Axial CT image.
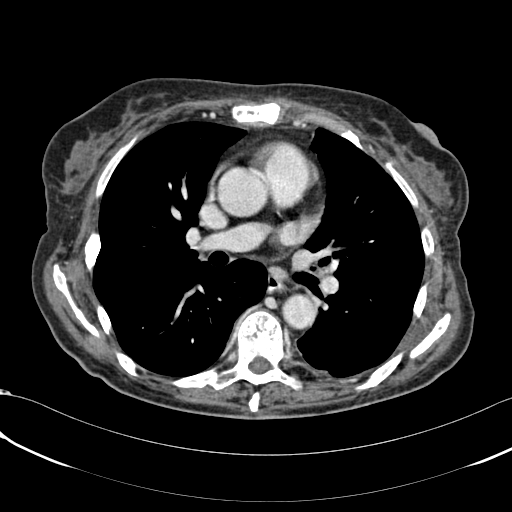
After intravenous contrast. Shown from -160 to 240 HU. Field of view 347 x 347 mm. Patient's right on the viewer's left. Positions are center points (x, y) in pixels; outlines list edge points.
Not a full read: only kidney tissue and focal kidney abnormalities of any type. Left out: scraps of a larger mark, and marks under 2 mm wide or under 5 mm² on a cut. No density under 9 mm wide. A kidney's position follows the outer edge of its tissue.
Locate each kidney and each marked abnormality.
The slice lies above the level of the kidneys, by about 10 cm; no kidney tissue is cut.